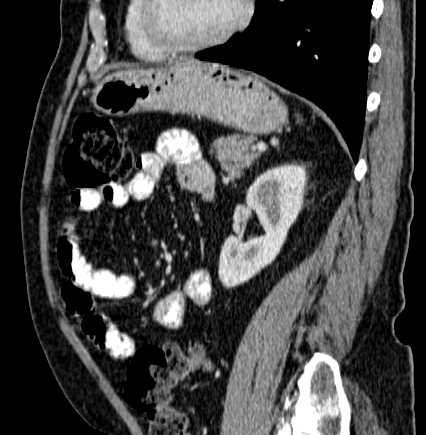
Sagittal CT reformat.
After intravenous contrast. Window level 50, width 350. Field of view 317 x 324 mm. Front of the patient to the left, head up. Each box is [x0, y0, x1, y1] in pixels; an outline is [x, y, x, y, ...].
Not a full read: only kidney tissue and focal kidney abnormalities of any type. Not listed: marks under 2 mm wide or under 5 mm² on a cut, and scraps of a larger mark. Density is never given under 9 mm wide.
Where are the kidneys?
The left renal parenchyma is at [216, 161, 309, 290].
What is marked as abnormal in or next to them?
No focal abnormality is recorded in the left kidney on this cut.